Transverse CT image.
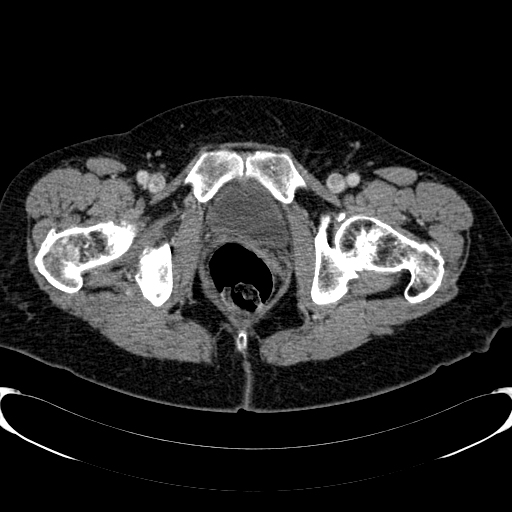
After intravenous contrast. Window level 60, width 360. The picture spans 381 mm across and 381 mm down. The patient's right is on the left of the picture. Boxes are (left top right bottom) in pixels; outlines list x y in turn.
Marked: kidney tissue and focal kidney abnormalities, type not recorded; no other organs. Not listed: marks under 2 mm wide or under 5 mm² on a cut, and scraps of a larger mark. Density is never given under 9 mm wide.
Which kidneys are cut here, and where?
The slice lies below the level of the kidneys, by roughly 15 cm; no kidney tissue is cut.
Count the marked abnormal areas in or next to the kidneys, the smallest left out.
None.